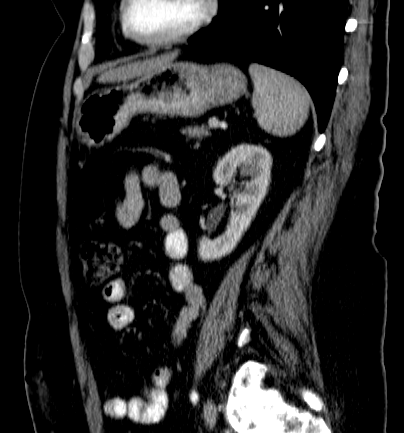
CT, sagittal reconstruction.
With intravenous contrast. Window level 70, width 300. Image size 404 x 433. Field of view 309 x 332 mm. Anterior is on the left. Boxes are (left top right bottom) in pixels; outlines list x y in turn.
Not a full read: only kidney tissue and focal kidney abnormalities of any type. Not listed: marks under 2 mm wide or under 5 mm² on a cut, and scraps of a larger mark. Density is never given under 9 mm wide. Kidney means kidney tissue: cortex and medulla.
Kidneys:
The left renal parenchyma is at (197 142 275 262).
The left kidney shows no marked focal abnormality here.